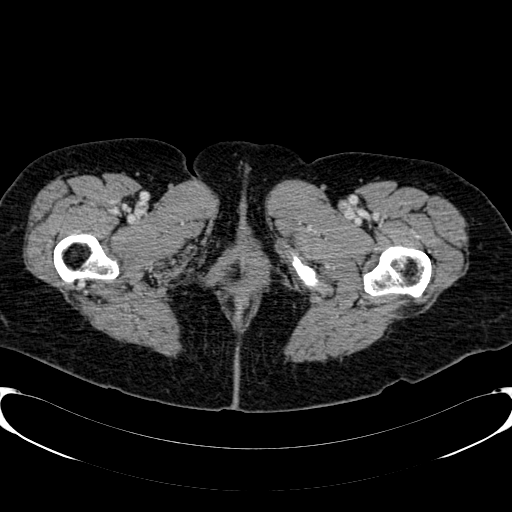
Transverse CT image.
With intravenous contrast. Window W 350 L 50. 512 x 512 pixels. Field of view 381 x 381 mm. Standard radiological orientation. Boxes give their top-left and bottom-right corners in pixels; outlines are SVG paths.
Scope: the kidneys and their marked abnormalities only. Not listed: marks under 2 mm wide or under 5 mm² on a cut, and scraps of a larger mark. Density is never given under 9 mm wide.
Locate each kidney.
The slice lies below the level of the kidneys, by roughly 20 cm; no kidney tissue is cut.
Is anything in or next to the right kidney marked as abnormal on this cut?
No.
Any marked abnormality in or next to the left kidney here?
No.